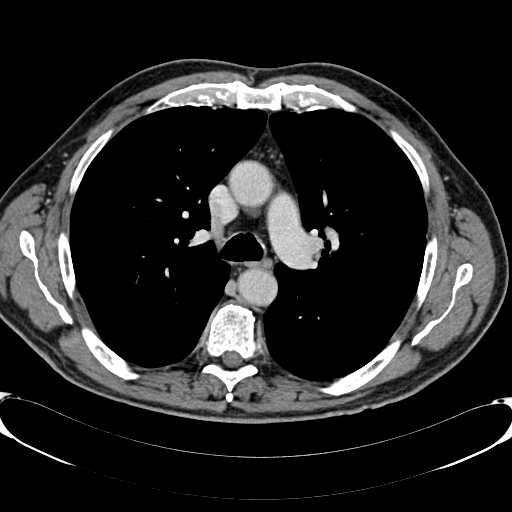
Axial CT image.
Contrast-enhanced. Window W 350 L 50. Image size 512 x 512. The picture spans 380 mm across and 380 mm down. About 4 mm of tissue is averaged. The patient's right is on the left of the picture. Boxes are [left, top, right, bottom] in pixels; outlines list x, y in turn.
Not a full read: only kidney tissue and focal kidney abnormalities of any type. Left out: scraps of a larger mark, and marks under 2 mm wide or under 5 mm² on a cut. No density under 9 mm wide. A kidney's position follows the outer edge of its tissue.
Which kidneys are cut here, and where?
No kidney is on this slice, which lies about 17 cm above the level of the kidneys.
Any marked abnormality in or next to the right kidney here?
No.
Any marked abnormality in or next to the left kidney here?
No.